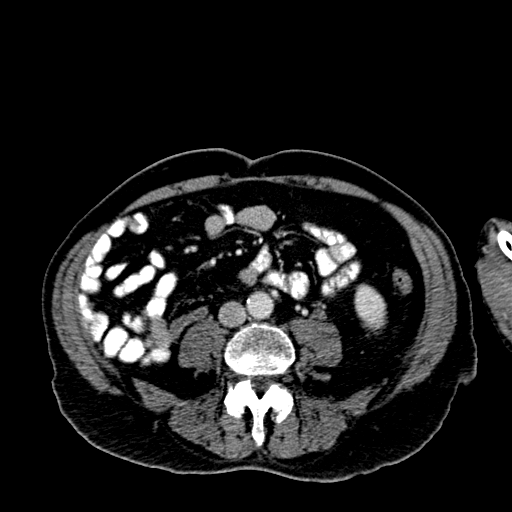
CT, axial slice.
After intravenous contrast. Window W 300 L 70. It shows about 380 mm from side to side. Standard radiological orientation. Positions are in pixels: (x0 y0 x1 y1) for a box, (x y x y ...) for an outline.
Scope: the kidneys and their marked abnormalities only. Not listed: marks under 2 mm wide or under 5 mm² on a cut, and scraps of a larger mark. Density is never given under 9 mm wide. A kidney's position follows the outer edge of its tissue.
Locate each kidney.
No right kidney on this image. Left kidney tissue: outline (361 286 372 287 378 294 380 294 384 300 385 325 380 330 375 331 366 327 364 325 364 322 362 321 360 316 357 313 356 292 358 287), at the level of its lower pole.
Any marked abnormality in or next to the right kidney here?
No.
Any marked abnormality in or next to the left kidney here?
No. No focal abnormality is recorded in the left kidney on this cut.